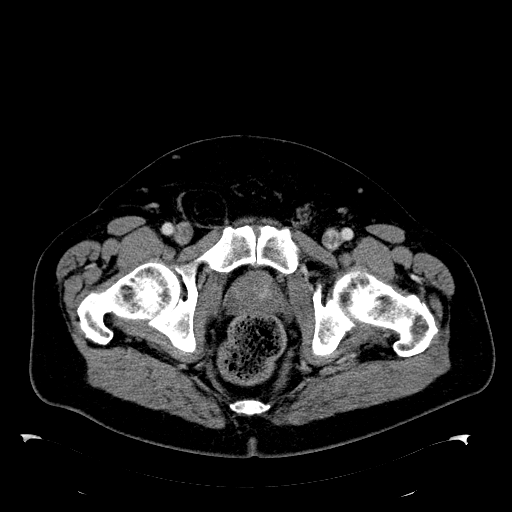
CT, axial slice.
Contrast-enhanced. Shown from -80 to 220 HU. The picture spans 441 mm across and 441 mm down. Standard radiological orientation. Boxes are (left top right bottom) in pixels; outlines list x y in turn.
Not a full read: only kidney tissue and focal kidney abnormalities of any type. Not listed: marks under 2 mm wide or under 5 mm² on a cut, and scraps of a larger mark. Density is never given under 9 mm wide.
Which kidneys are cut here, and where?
No kidney is on this slice, which lies about 20 cm below the level of the kidneys.
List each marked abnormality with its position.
None.